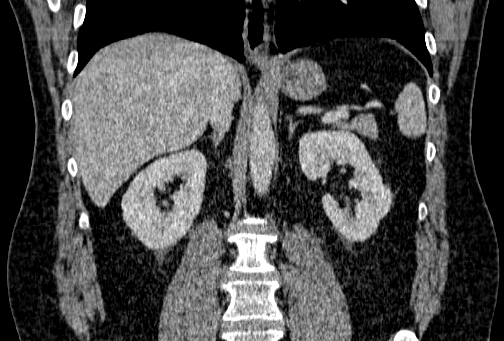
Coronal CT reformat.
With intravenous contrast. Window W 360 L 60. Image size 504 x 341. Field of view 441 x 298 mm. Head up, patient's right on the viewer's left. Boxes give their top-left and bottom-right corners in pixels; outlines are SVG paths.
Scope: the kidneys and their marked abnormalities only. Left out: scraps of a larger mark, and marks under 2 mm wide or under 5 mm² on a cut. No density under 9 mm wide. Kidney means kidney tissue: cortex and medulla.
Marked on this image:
Right kidney x1=120 y1=149 x2=209 y2=252. Left kidney tissue: x1=297 y1=130 x2=394 y2=244.
No lesion is recorded in the left kidney on this cut.